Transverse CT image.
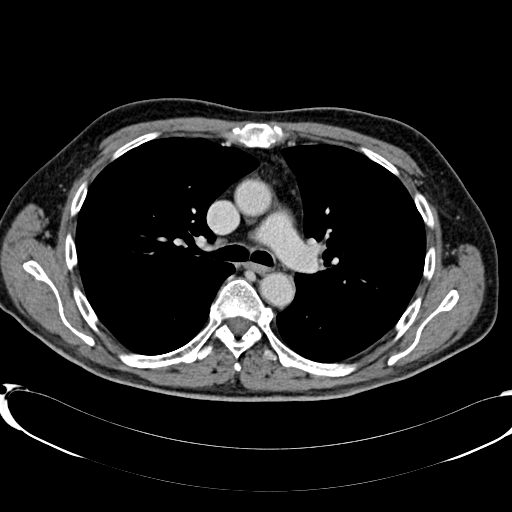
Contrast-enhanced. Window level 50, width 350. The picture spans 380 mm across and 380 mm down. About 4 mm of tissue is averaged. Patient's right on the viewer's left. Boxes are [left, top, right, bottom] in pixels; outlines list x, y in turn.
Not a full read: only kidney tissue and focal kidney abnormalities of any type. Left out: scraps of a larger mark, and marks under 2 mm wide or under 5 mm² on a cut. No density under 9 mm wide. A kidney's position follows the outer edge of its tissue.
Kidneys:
No kidney is on this slice, which lies roughly 21 cm above the level of the kidney.